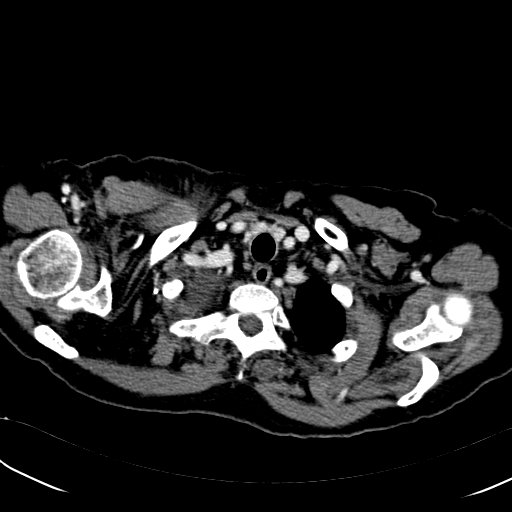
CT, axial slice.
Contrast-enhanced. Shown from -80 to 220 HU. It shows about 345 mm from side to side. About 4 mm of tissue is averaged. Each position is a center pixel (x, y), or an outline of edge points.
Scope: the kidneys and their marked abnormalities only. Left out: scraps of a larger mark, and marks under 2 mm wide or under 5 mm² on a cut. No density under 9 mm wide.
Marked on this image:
No kidney is on this slice, which lies roughly 24 cm above the level of the kidney.